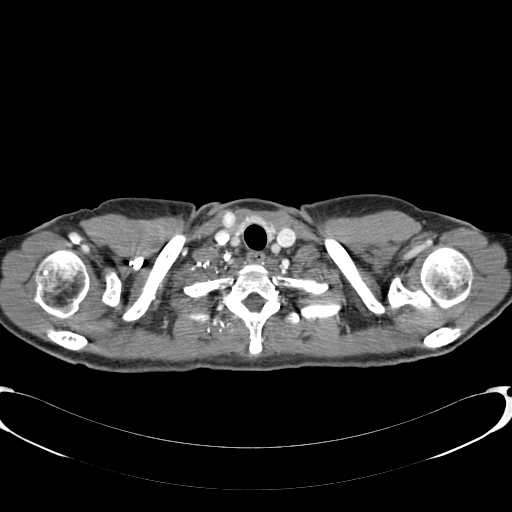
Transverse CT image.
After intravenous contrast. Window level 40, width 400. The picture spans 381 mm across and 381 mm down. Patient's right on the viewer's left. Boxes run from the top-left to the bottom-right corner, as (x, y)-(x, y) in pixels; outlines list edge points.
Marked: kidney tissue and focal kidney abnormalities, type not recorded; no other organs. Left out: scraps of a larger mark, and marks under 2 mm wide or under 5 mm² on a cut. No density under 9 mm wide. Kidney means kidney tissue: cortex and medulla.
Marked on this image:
This slice is roughly 25 cm above the level of the kidneys and shows no kidney.